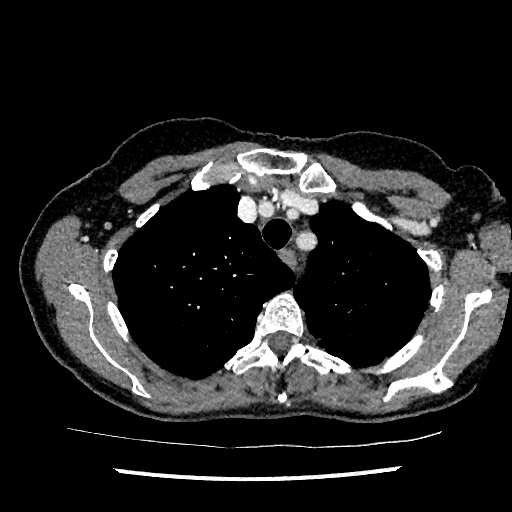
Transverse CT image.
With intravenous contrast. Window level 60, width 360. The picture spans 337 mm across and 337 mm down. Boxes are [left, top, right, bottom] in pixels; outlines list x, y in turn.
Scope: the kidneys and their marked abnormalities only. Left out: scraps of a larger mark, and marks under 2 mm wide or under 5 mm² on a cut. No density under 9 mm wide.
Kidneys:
This slice is about 22 cm above the level of the kidneys and shows no kidney.